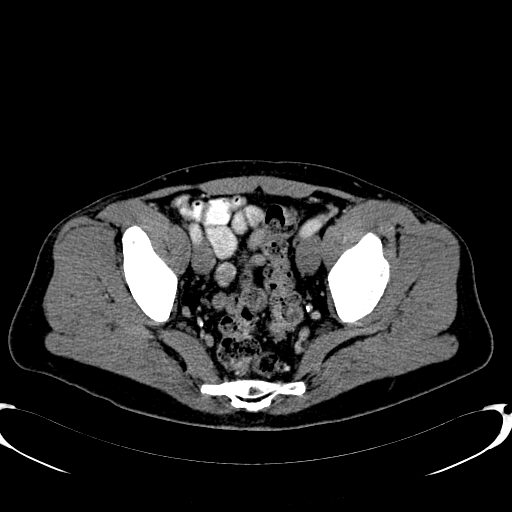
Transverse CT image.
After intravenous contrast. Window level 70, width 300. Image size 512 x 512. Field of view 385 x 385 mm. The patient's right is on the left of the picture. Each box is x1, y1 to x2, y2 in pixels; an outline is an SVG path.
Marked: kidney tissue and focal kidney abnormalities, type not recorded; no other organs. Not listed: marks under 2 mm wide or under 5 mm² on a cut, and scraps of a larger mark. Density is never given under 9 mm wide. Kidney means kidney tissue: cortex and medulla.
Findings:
The slice lies below the level of the kidneys, by about 12 cm; no kidney tissue is cut.